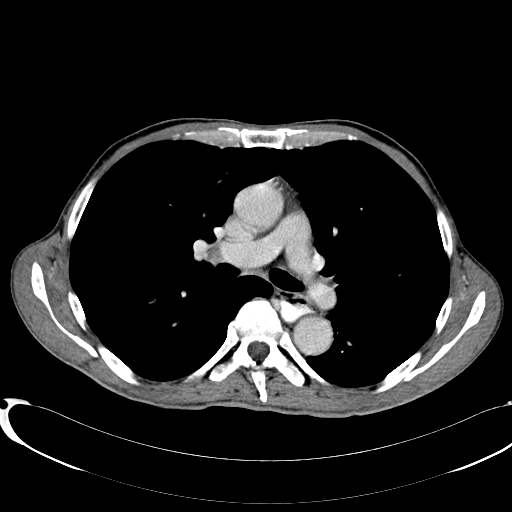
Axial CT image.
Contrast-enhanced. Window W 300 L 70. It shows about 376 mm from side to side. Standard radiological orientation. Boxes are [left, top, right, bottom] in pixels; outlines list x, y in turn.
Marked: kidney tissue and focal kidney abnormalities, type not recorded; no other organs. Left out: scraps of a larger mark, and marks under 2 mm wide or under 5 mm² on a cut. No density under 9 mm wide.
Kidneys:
The slice lies above the level of the kidneys, by about 14 cm; no kidney tissue is cut.